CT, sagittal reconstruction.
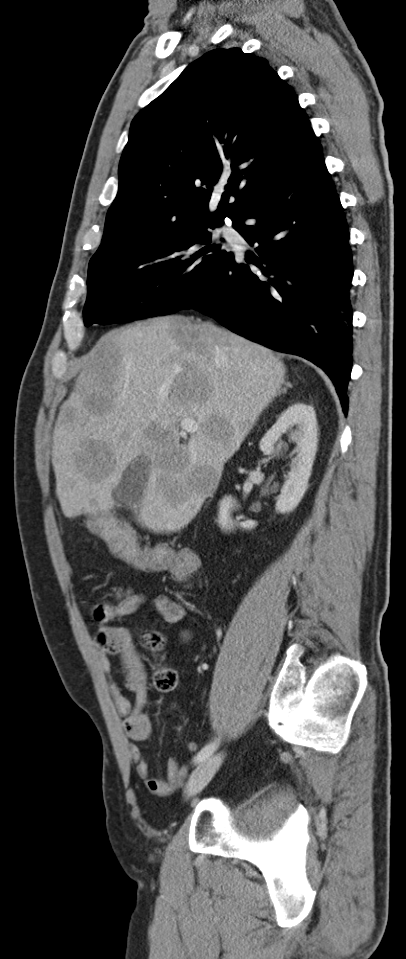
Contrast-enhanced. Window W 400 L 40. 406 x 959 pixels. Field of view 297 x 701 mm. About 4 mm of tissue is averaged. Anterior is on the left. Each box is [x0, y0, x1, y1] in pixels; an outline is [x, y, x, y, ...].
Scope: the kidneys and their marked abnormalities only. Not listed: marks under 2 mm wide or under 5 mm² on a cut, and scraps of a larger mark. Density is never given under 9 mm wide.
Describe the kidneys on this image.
Right kidney tissue: in three parts, outline [227, 496, 230, 496, 235, 502, 235, 508, 232, 512, 232, 517, 234, 519, 235, 527, 230, 532, 223, 530, 219, 523, 220, 505, 223, 499], [238, 518, 258, 531] and outline [297, 402, 305, 403, 312, 408, 315, 413, 317, 420, 317, 448, 314, 461, 312, 464, 311, 474, 308, 480, 308, 487, 302, 499, 298, 503, 296, 508, 292, 511, 280, 512, 277, 508, 278, 497, 281, 494, 283, 486, 286, 481, 286, 477, 290, 470, 293, 457, 297, 455, 294, 453, 294, 450, 297, 447, 297, 444, 291, 439, 290, 434, 288, 432, 282, 436, 279, 444, 269, 456, 264, 455, 260, 448, 260, 443, 278, 418, 290, 406].
Abnormality of the right kidney, at [268, 446, 283, 459]; seen only at its margin on this cut.